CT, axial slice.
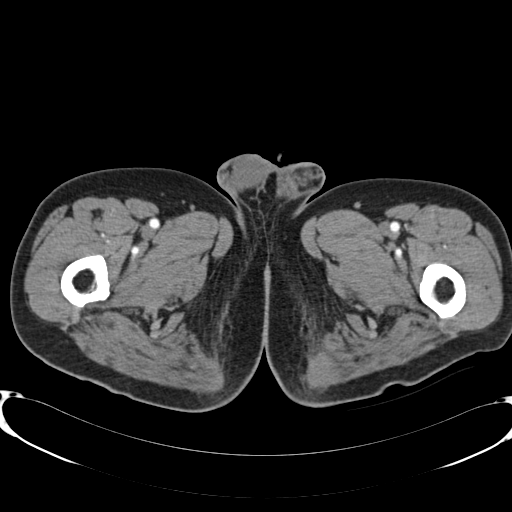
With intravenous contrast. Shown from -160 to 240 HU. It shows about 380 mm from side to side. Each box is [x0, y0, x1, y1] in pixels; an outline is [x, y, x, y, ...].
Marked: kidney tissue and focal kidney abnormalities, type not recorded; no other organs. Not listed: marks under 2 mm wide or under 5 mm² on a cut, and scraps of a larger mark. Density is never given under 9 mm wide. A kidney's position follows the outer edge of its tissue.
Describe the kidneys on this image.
No kidney is on this slice, which lies about 28 cm below the level of the kidneys.